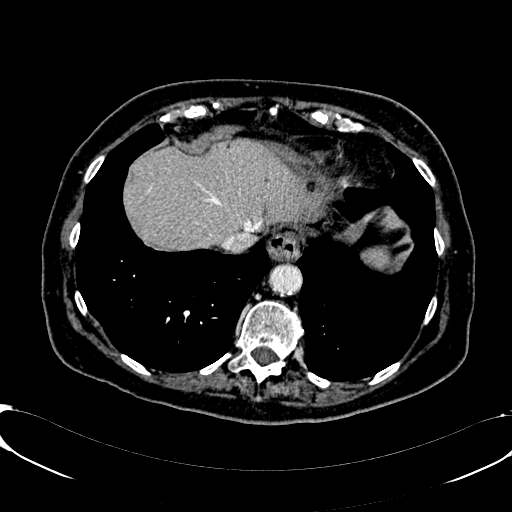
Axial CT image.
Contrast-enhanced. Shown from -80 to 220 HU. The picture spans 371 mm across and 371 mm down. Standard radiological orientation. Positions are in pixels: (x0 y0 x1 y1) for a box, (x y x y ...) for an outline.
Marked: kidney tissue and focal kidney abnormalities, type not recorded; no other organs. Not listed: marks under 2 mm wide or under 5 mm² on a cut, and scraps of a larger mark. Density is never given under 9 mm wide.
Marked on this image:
This slice is less than 3 cm above the level of the kidneys and shows no kidney.